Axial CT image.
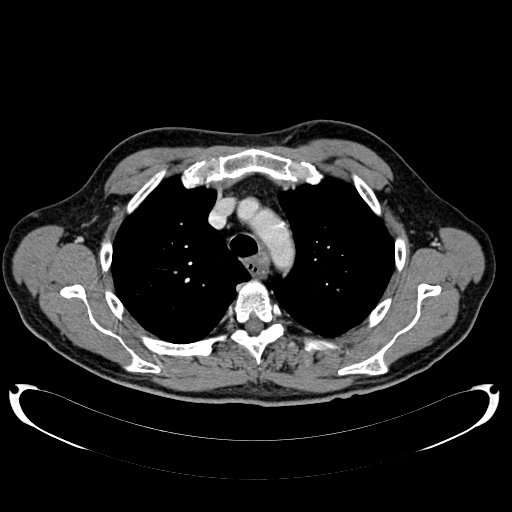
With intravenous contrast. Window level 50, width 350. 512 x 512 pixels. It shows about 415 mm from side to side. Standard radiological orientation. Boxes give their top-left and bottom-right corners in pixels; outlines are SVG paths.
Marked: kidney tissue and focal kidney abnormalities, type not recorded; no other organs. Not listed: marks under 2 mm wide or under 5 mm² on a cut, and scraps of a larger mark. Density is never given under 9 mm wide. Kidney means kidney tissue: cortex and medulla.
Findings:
This slice is roughly 19 cm above the level of the kidneys and shows no kidney.